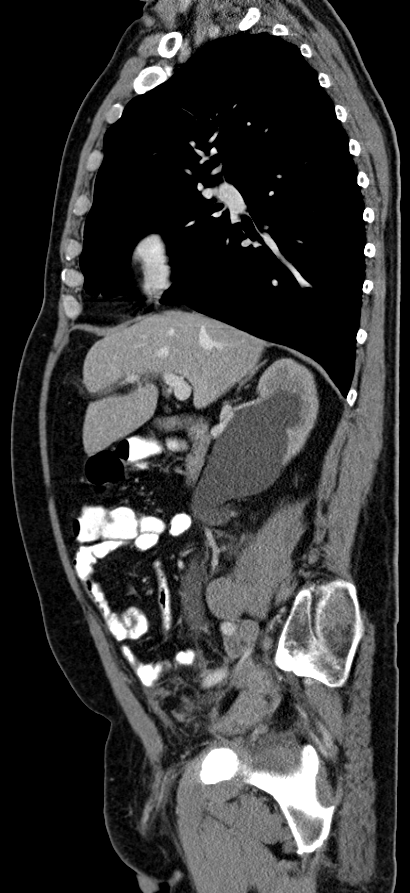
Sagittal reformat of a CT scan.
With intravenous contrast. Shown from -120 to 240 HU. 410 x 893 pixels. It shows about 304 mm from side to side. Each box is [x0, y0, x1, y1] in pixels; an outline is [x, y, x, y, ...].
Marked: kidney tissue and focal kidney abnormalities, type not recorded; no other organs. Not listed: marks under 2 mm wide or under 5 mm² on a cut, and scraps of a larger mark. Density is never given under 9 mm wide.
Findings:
Right kidney tissue: [257, 357, 321, 458].
The right kidney shows no marked lesion here.